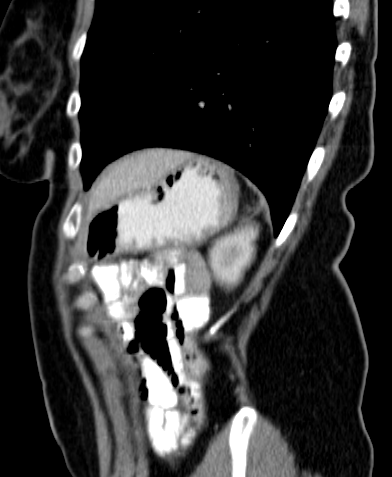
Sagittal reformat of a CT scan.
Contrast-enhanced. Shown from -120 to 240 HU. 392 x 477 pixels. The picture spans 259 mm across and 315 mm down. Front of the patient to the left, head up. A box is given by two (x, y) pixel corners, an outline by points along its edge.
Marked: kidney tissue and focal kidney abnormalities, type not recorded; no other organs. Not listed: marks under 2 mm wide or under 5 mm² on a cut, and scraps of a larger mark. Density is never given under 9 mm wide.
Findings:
The left renal parenchyma is at (207, 221)-(259, 291).
The left kidney shows no marked focal abnormality here.